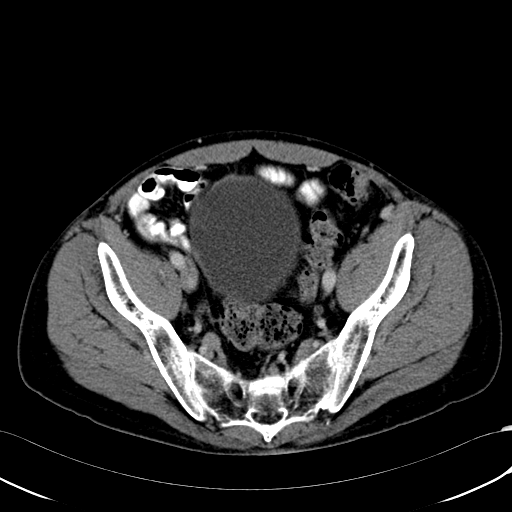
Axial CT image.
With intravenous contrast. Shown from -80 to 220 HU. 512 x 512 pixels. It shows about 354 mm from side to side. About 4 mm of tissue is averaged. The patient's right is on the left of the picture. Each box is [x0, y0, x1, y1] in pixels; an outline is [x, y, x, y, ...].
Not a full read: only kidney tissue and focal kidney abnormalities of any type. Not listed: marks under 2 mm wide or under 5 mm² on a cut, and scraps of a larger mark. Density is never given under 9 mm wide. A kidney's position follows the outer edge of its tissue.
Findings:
The slice lies below the level of the kidneys, by about 10 cm; no kidney tissue is cut.